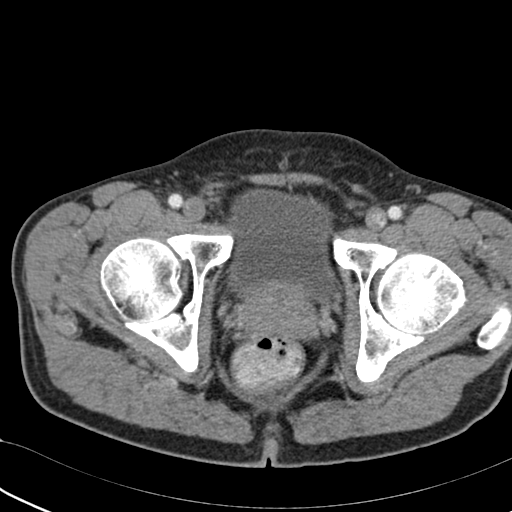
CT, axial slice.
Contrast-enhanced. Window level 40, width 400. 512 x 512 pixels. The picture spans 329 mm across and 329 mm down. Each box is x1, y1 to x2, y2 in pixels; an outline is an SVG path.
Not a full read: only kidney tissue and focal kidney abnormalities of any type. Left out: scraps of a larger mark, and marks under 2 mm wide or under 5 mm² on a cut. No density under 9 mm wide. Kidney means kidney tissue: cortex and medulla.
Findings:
This slice is roughly 18 cm below the level of the kidney and shows no kidney.